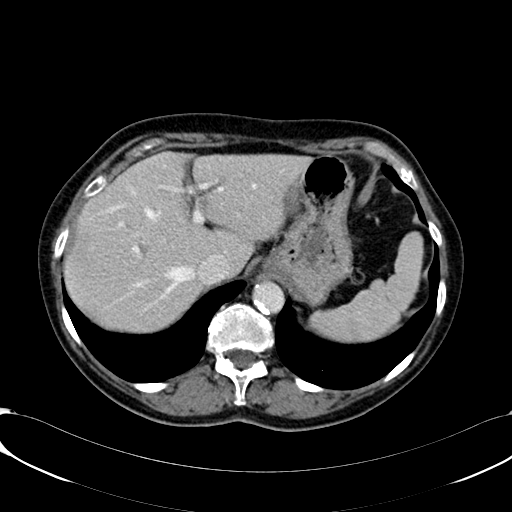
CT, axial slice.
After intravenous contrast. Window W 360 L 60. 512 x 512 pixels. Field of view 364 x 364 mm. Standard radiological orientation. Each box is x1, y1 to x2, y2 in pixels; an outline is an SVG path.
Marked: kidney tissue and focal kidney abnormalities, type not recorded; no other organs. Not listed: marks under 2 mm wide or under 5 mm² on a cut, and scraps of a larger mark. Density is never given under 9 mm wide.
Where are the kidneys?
No kidney is on this slice, which lies about 4 cm above the level of the kidneys.
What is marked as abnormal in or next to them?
None.